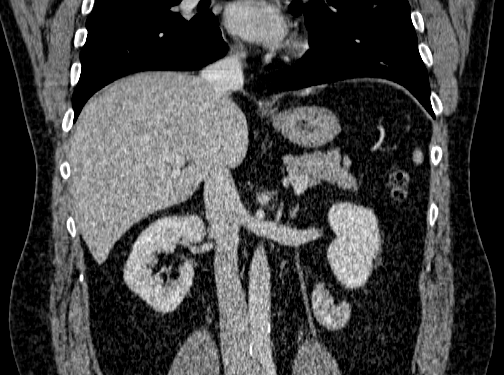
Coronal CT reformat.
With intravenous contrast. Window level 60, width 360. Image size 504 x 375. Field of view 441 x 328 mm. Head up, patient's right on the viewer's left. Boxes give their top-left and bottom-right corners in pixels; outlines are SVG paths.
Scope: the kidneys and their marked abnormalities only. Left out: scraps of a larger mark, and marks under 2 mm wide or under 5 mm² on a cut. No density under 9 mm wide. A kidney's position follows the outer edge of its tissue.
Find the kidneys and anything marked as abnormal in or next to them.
The right renal parenchyma is at x1=123 y1=214 x2=207 y2=316. The left renal parenchyma is at x1=326 y1=202 x2=381 y2=288.
- Lesion of the right kidney, at x1=163 y1=306 x2=168 y2=311; under 5 mm on this cut.